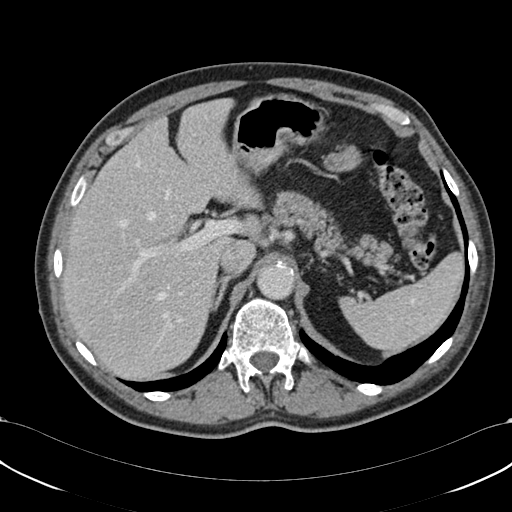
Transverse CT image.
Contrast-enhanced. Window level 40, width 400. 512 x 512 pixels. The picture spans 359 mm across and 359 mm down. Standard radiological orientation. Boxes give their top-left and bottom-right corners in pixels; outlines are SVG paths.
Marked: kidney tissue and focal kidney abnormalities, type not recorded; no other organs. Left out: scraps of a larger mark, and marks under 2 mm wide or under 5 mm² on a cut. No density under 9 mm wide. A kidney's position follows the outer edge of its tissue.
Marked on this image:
No kidney is on this slice, which lies less than 3 cm above the level of the kidneys.